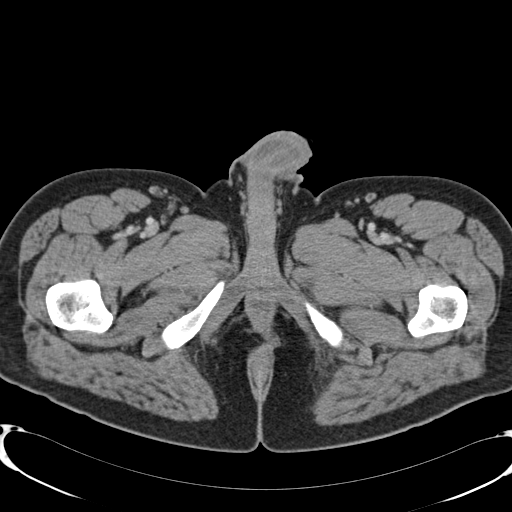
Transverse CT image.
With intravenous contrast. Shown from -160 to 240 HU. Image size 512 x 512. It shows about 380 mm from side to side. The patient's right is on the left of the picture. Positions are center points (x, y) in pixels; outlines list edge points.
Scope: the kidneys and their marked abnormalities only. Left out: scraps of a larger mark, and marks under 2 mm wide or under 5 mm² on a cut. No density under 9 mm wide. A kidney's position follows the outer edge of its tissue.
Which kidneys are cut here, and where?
No kidney is on this slice, which lies about 28 cm below the level of the kidneys.
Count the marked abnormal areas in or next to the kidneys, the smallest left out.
None.